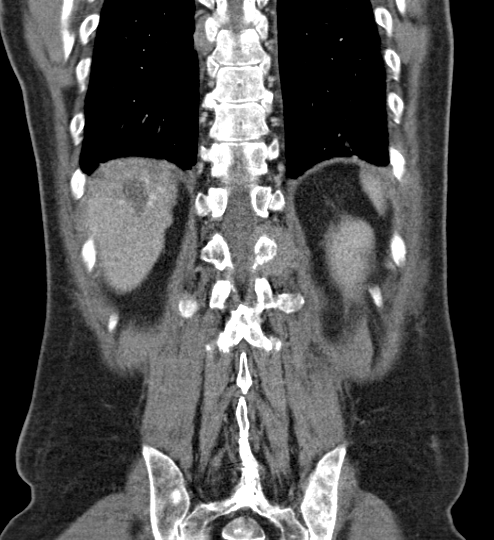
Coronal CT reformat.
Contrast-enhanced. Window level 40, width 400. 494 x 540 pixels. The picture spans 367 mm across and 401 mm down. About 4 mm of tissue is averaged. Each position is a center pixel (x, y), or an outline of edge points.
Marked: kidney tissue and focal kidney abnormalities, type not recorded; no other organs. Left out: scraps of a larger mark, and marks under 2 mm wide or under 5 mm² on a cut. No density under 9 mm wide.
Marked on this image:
The right kidney is not seen on this cut. Left kidney tissue: outline (346, 218) (350, 220) (361, 221) (370, 226) (371, 228) (372, 249) (371, 255) (366, 259) (366, 268) (368, 272) (368, 281) (366, 283) (343, 283) (334, 276) (334, 273) (331, 268) (330, 253) (333, 248) (334, 224) (338, 219) (343, 220).
No focal lesion is recorded in the left kidney on this cut.